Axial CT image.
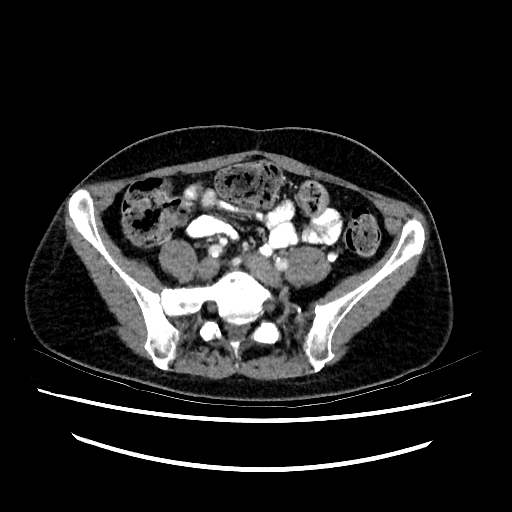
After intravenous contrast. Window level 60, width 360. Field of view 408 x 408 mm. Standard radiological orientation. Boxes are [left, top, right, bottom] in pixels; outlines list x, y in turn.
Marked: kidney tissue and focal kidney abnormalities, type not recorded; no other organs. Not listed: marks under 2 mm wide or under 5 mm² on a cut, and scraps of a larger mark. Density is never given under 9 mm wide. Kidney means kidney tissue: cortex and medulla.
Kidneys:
The slice lies below the level of the kidneys, by roughly 7 cm; no kidney tissue is cut.